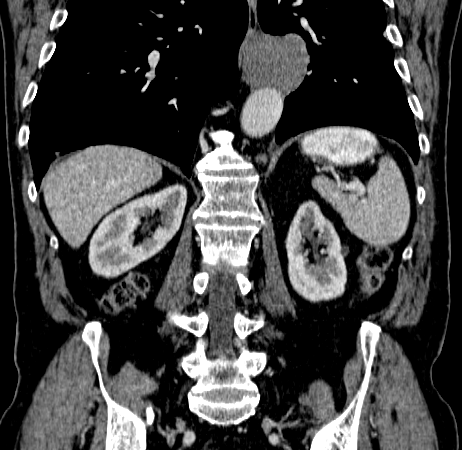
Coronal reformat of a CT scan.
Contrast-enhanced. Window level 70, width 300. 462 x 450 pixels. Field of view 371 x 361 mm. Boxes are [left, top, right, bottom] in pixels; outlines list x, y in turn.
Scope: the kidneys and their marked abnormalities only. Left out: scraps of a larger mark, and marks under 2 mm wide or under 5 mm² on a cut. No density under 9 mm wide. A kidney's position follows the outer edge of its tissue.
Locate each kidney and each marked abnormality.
The right renal parenchyma is at [87, 181, 189, 280]. Left kidney tissue: [283, 198, 349, 303].
No abnormality is recorded in either kidney on this cut.